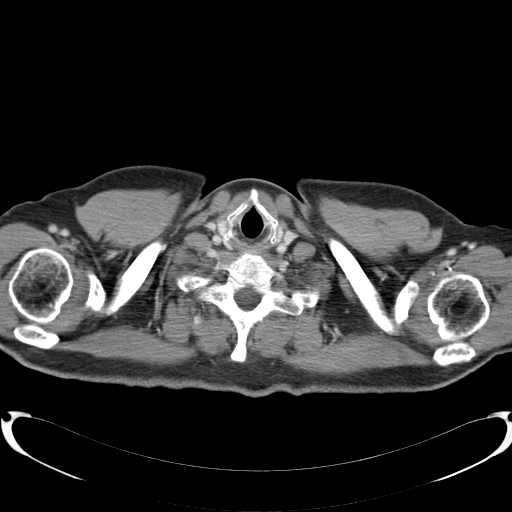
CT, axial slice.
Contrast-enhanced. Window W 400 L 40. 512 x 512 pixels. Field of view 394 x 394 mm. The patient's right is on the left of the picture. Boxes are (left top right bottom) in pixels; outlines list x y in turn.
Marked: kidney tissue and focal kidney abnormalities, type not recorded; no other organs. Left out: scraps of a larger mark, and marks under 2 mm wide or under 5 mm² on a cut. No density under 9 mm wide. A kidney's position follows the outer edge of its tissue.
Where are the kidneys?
This slice is roughly 27 cm above the level of the kidneys and shows no kidney.
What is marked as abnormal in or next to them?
None.